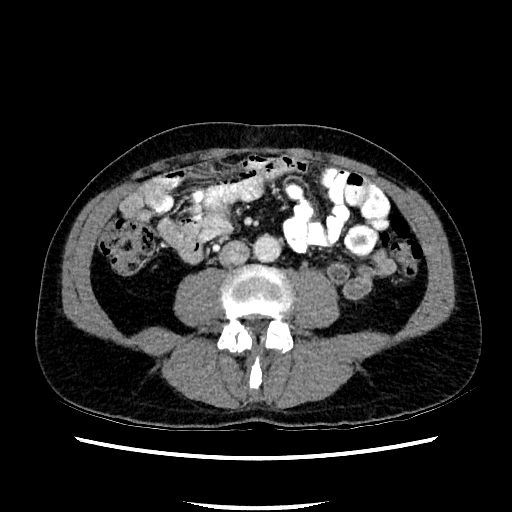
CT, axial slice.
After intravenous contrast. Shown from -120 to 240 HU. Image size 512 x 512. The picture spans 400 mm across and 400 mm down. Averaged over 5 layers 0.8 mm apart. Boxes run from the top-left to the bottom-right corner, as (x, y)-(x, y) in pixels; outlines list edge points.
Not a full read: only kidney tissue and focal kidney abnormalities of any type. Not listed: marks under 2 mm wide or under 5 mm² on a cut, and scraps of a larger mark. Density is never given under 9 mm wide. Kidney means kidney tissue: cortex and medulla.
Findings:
No kidney is on this slice, which lies less than 3 cm below the level of the kidneys.